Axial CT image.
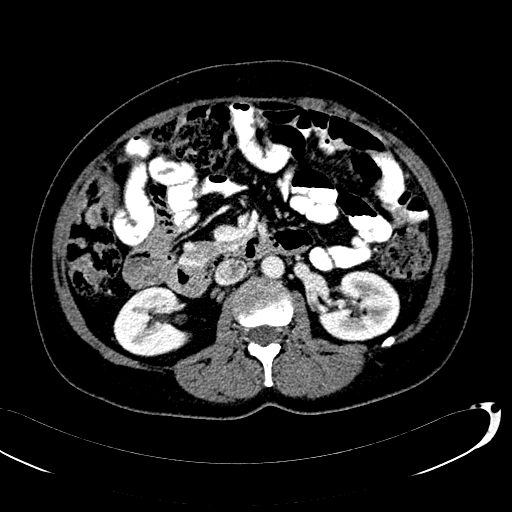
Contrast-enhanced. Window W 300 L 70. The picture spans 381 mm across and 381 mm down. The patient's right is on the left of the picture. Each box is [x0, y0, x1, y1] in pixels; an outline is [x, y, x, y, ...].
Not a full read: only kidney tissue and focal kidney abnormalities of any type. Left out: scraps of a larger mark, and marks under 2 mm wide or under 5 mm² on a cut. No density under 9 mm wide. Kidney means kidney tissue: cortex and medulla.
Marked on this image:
Right kidney tissue: outline [150, 287, 165, 288, 174, 292, 176, 304, 175, 308, 154, 308, 148, 314, 148, 323, 150, 325, 157, 323, 169, 324, 180, 332, 189, 333, 189, 337, 187, 341, 179, 348, 173, 349, 172, 351, 160, 353, 156, 356, 144, 356, 138, 355, 137, 353, 126, 351, 118, 343, 113, 327, 118, 314, 120, 313, 121, 309, 124, 307, 126, 302, 136, 294], at the level of its middle third. Left kidney tissue: outline [352, 271, 368, 271, 369, 273, 379, 275, 384, 280, 386, 280, 398, 294, 400, 301, 400, 310, 398, 317, 394, 325, 383, 335, 376, 336, 372, 339, 367, 340, 344, 340, 340, 339, 339, 337, 333, 336, 324, 328, 323, 324, 321, 323, 321, 315, 327, 312, 351, 312, 353, 316, 356, 317, 366, 312, 365, 310, 360, 310, 359, 300, 353, 302, 350, 298, 344, 296, 341, 292, 341, 280, 343, 279, 345, 274, 351, 273], cut through its middle third.
No focal abnormality is marked in either kidney on this image.